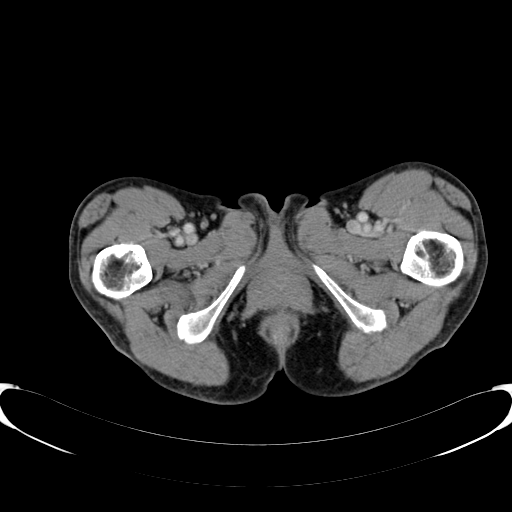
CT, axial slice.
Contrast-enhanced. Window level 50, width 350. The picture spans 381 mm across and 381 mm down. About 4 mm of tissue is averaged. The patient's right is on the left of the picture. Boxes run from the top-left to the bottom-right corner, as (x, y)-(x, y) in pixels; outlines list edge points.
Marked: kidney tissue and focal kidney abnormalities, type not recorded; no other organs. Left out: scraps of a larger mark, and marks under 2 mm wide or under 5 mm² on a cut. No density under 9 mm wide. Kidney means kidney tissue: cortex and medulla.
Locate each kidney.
No kidney is on this slice, which lies roughly 18 cm below the level of the kidneys.
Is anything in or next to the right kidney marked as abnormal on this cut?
No.
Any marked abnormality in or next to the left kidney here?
No.